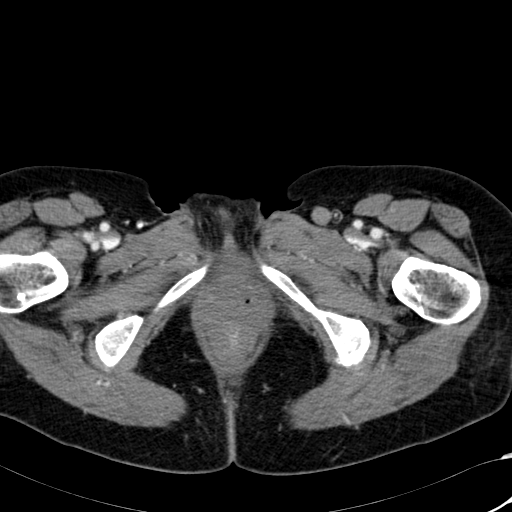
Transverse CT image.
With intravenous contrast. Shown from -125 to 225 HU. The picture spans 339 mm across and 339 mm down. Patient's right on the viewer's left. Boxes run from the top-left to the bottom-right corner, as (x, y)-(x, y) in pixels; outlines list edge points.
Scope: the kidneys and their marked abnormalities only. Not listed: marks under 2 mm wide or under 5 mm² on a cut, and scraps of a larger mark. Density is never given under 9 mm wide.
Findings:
The slice lies below the level of the kidney, by about 21 cm; no kidney tissue is cut.